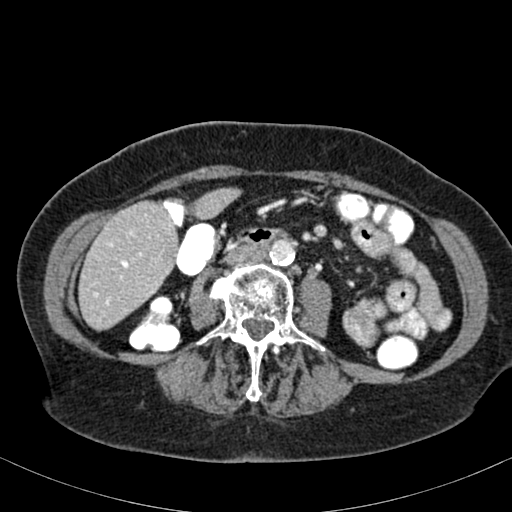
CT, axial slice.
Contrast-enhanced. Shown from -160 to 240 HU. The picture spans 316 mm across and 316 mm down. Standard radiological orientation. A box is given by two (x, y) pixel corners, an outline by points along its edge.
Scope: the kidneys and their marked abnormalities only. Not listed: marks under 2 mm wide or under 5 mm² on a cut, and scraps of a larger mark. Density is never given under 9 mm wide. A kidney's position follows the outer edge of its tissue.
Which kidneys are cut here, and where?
The slice lies below the level of the kidneys, by less than 3 cm; no kidney tissue is cut.
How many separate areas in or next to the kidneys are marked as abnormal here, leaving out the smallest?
None.